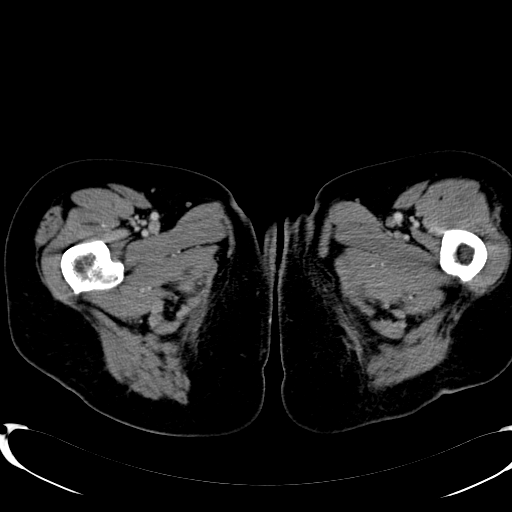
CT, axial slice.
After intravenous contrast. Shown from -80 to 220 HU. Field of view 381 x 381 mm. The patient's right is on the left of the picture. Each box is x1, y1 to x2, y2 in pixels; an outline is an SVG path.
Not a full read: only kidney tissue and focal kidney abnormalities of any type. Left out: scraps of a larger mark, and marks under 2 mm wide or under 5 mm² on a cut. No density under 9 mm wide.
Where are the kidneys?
The slice lies below the level of the kidneys, by roughly 23 cm; no kidney tissue is cut.
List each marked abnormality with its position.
None.